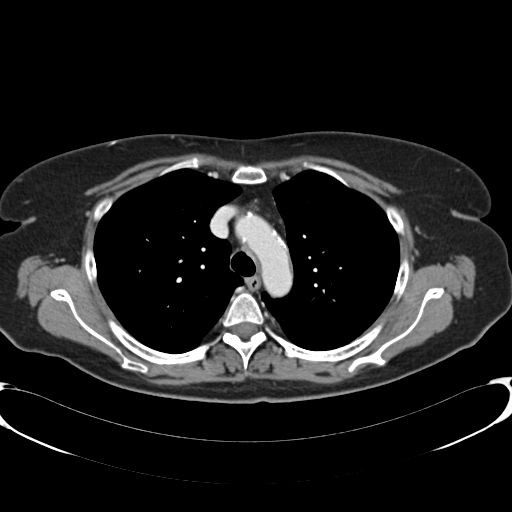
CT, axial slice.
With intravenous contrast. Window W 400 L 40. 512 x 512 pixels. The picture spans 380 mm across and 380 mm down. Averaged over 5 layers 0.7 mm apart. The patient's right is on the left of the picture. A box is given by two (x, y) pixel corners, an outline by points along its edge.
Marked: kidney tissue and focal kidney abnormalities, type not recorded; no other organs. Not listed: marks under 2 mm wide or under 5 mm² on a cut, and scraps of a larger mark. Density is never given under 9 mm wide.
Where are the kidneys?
No kidney is on this slice, which lies about 20 cm above the level of the kidney.
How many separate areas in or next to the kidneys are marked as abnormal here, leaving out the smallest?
None.